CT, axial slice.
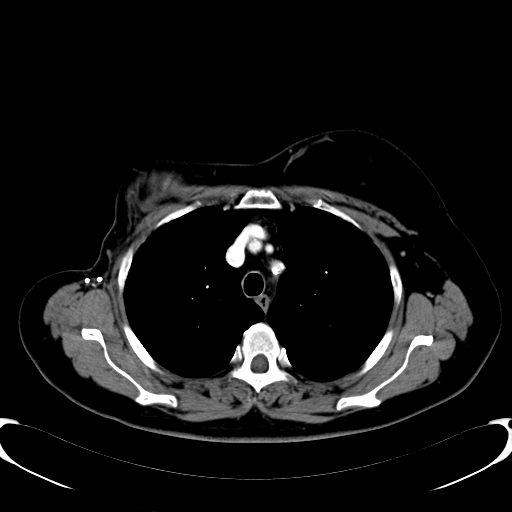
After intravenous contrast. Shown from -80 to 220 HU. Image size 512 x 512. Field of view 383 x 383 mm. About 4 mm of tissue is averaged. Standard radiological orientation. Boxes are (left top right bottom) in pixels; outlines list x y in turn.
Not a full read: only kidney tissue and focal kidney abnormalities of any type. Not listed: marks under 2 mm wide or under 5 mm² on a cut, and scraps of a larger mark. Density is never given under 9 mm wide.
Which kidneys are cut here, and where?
This slice is about 21 cm above the level of the kidneys and shows no kidney.
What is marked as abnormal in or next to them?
None.